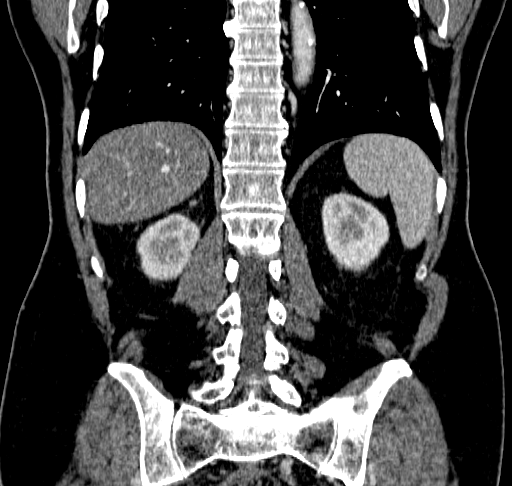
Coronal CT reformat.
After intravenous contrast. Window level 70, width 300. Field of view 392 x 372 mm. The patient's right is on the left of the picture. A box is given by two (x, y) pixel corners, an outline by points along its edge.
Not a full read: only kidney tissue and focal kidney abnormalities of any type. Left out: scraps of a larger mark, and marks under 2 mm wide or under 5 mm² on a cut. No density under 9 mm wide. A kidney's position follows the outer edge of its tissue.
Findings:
Right kidney tissue: (136, 210)-(202, 280). Left kidney (321, 190)-(391, 270).
No focal abnormality is marked in either kidney on this image.